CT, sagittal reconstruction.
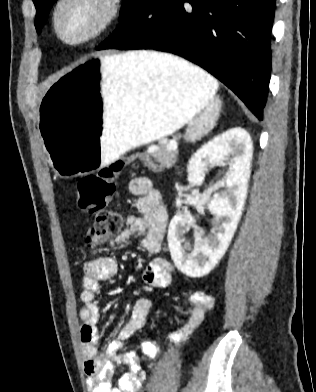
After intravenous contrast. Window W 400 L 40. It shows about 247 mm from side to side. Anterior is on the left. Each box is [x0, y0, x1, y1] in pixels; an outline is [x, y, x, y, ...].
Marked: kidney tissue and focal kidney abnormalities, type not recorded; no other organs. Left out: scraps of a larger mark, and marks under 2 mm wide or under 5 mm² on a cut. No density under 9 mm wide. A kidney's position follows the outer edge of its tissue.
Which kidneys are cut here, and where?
Left kidney tissue: [165, 125, 256, 280].
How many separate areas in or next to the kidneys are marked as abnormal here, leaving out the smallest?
None.
The left kidney shows no marked abnormality here.